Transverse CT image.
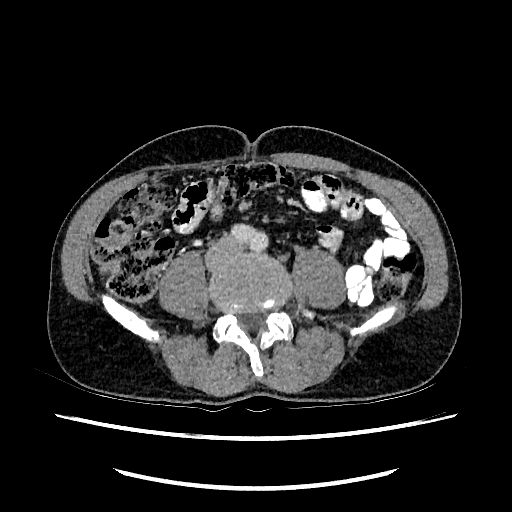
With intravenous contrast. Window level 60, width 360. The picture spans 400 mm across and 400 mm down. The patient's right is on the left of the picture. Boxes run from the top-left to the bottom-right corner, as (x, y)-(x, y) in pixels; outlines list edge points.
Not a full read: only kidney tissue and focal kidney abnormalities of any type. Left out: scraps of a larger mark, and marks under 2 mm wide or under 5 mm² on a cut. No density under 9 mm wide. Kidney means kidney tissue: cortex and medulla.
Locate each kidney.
No kidney is on this slice, which lies about 3 cm below the level of the kidneys.
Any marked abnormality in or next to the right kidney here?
No.
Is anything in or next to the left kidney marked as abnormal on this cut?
No.